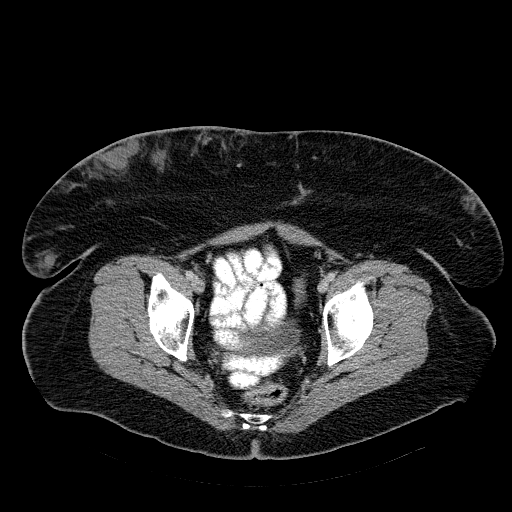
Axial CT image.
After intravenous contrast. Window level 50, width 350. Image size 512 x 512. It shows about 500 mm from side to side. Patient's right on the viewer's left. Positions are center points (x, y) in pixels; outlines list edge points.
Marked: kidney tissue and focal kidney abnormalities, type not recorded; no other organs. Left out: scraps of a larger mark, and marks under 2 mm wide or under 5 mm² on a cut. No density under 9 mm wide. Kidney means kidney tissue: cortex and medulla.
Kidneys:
This slice is roughly 18 cm below the level of the kidneys and shows no kidney.